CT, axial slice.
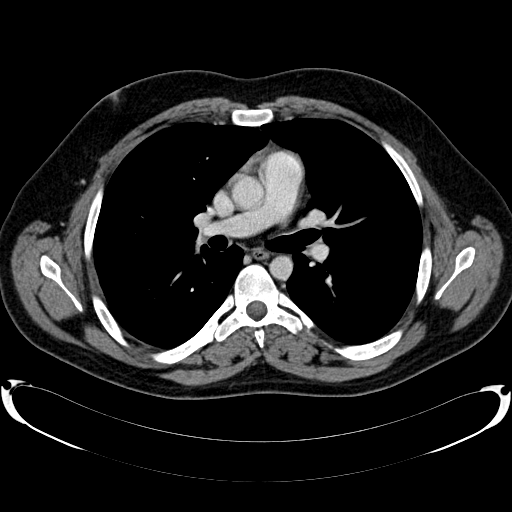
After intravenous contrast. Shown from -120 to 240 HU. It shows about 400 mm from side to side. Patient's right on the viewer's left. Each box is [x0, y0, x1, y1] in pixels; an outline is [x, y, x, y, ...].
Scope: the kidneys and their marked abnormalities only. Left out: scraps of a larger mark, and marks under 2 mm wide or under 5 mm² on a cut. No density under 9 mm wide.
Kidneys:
No kidney is on this slice, which lies roughly 17 cm above the level of the kidneys.